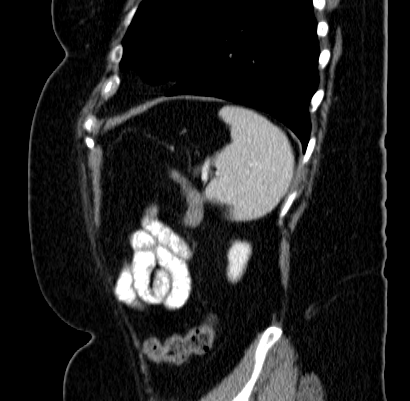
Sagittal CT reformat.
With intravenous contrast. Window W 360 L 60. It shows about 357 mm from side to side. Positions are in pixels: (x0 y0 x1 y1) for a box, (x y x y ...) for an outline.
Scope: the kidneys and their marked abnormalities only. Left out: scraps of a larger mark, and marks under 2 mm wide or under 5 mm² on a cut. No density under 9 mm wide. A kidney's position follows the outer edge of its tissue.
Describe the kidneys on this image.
Left kidney (226 240 252 282).
No abnormality is recorded in the left kidney on this cut.